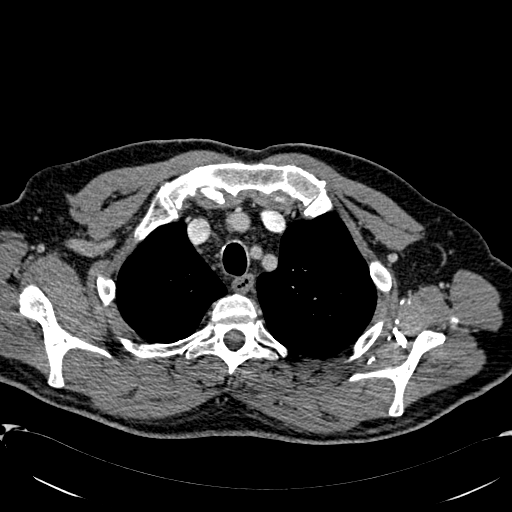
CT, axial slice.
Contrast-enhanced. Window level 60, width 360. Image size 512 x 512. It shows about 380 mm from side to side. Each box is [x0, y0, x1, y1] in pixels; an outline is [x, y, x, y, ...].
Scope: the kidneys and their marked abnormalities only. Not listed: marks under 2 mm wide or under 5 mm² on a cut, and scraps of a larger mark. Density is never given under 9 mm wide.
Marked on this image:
The slice lies above the level of the kidney, by about 25 cm; no kidney tissue is cut.